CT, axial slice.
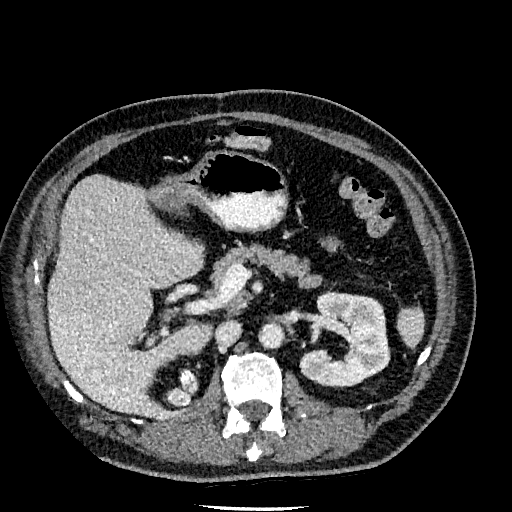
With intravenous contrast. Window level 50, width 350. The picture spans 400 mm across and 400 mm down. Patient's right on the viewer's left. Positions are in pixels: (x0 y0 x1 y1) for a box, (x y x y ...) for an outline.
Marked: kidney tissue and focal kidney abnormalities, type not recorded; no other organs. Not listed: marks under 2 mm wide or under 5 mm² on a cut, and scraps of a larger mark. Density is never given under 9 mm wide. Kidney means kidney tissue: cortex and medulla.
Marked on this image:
The right kidney is absent. The left renal parenchyma is at (298 292 391 387), cut through its interpolar region.
No focal lesion is recorded in the left kidney on this cut.